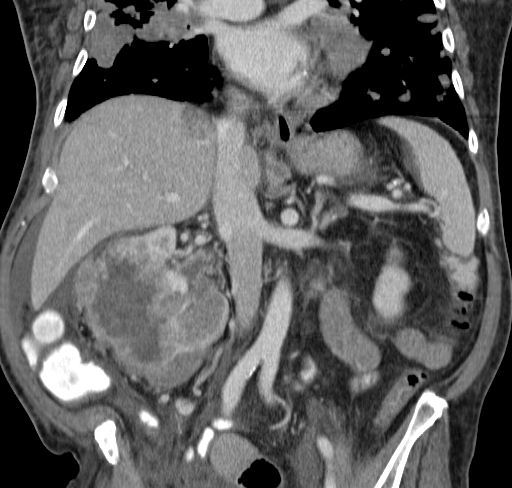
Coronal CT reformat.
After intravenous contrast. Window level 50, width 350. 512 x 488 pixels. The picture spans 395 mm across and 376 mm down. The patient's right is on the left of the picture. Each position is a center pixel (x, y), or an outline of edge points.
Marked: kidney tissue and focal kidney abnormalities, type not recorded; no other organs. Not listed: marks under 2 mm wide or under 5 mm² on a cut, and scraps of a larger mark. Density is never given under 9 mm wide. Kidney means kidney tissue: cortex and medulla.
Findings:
Right kidney tissue: outline (163, 226) (171, 226) (176, 231) (175, 251) (172, 256) (165, 262) (154, 251) (152, 251) (150, 248) (152, 246) (152, 245) (148, 241) (146, 241) (144, 239) (137, 239) (138, 236) (147, 234) (149, 232). Left kidney tissue: outline (392, 249) (396, 249) (401, 253) (401, 264) (410, 277) (411, 285) (410, 289) (404, 297) (404, 309) (402, 314) (392, 321) (386, 321) (380, 317) (375, 309) (373, 304) (373, 293) (376, 287) (378, 277).
The right kidney has a focal lesion of 124 mm, outline (125, 237) (135, 237) (138, 239) (145, 239) (151, 242) (152, 247) (150, 248) (155, 251) (167, 264) (171, 266) (181, 276) (188, 276) (188, 285) (186, 287) (187, 290) (196, 288) (198, 284) (201, 282) (210, 282) (213, 284) (219, 292) (222, 292) (222, 298) (228, 309) (224, 332) (220, 340) (212, 344) (209, 348) (210, 351) (212, 352) (208, 357) (210, 359) (200, 364) (199, 370) (186, 383) (177, 387) (170, 387) (166, 391) (153, 391) (146, 381) (133, 381) (142, 378) (139, 377) (133, 377) (131, 373) (127, 373) (124, 369) (114, 367) (117, 364) (116, 362) (118, 360) (116, 358) (112, 356) (112, 353) (109, 350) (88, 348) (88, 345) (93, 341) (90, 334) (91, 329) (84, 320) (84, 309) (86, 306) (80, 304) (77, 301) (79, 298) (73, 284) (73, 277) (77, 275) (80, 265) (88, 261) (87, 257) (90, 255) (99, 255) (104, 248) (109, 245) (114, 239) (120, 239); about 50 HU inside, lower than the kidney tissue beside it (about 85 HU).
No focal abnormality is marked in the left kidney on this image.